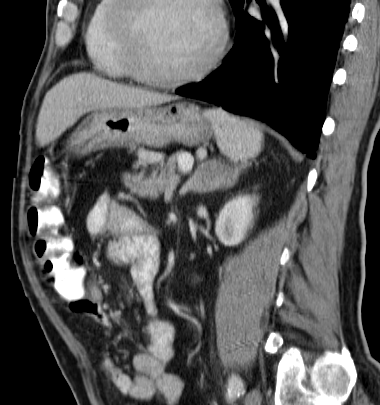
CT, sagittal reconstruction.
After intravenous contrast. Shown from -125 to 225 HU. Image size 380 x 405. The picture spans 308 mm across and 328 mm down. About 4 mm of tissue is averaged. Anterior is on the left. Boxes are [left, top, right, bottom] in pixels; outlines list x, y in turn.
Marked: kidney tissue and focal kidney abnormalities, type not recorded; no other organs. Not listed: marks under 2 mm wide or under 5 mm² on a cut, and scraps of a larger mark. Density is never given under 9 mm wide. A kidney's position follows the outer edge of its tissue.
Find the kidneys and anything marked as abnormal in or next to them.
Left kidney [213, 192, 257, 248].
- Focal abnormality of the left kidney, posterior upper third, 5 x 4 mm, at [252, 204, 259, 213].